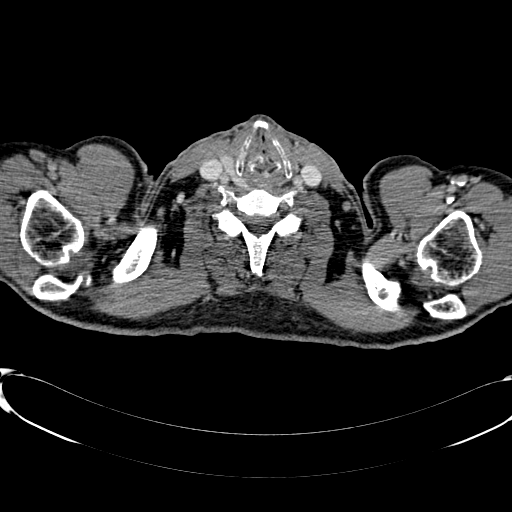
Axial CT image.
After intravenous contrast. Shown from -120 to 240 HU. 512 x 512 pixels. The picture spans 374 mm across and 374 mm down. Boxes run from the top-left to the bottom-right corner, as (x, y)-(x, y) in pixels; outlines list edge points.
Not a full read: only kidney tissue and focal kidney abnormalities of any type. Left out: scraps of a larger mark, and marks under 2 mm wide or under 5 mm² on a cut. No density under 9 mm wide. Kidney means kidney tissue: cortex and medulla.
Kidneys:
No kidney is on this slice, which lies roughly 29 cm above the level of the kidneys.